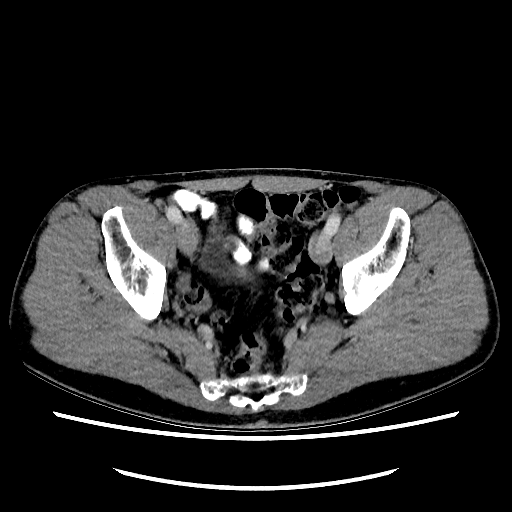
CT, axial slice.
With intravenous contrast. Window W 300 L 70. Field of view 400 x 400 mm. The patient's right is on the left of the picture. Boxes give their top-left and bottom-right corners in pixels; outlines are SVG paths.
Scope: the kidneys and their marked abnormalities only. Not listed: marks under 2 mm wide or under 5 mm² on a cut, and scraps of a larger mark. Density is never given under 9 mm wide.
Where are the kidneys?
No kidney is on this slice, which lies about 15 cm below the level of the kidneys.
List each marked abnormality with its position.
None.